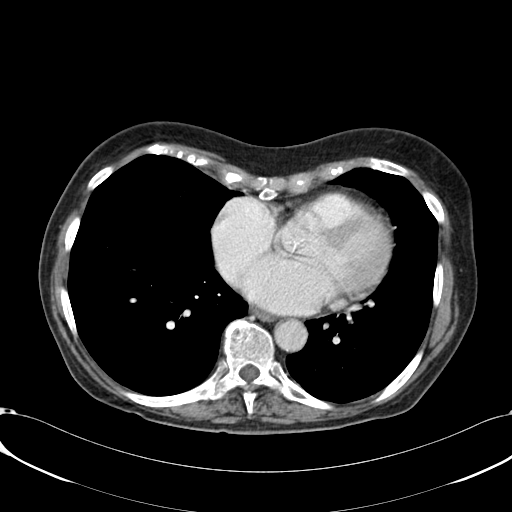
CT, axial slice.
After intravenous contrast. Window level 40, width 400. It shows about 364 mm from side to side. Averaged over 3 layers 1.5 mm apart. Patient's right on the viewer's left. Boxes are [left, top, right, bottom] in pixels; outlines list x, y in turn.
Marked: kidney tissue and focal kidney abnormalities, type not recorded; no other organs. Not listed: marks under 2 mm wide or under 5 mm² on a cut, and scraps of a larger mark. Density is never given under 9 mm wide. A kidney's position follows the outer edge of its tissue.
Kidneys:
No kidney is on this slice, which lies roughly 11 cm above the level of the kidneys.